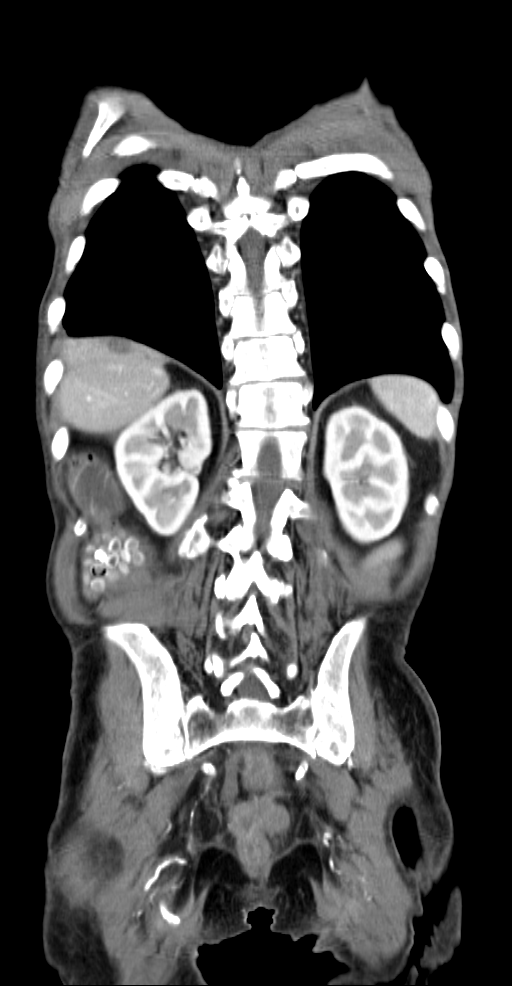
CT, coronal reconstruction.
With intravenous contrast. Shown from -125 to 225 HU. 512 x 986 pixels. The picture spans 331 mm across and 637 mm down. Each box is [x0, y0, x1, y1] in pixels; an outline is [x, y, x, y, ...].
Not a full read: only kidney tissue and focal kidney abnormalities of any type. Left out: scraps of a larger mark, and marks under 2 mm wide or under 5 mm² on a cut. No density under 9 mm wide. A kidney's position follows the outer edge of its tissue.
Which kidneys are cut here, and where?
Right kidney tissue: outline [193, 387, 197, 388, 205, 398, 205, 403, 209, 415, 212, 448, 200, 468, 194, 471, 198, 480, 198, 495, 191, 507, 188, 516, 173, 535, 164, 536, 156, 531, 148, 522, 144, 514, 136, 505, 130, 493, 124, 486, 117, 470, 115, 446, 122, 432, 135, 420, 154, 408, 165, 398]. Left kidney tissue: outline [346, 406, 361, 406, 370, 415, 374, 416, 388, 425, 397, 435, 400, 442, 400, 446, 402, 448, 403, 455, 406, 460, 408, 474, 408, 493, 407, 500, 404, 504, 404, 511, 402, 516, 395, 529, 383, 538, 377, 539, 370, 543, 359, 542, 346, 528, 337, 510, 332, 489, 324, 473, 324, 458, 327, 449, 327, 426, 329, 420, 333, 415, 340, 412].
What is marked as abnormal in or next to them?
No lesion is recorded in either kidney on this cut.